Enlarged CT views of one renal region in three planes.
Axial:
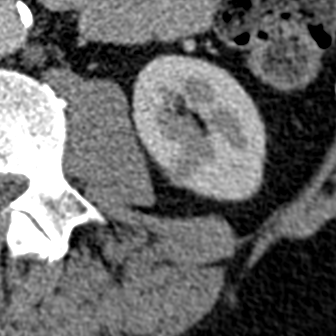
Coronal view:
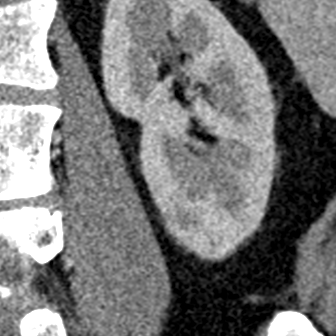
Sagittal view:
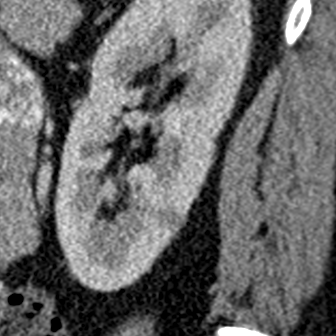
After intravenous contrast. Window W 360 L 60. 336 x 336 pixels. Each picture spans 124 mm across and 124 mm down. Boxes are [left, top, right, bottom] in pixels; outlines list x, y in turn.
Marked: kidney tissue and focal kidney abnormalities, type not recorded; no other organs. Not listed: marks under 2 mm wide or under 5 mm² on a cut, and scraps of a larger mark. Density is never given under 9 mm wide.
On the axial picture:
Left kidney tissue: outline [163, 56, 185, 56, 187, 58, 204, 60, 215, 65, 219, 69, 230, 73, 254, 104, 265, 127, 267, 136, 267, 156, 260, 186, 257, 193, 250, 199, 209, 199, 199, 193, 185, 188, 179, 183, 186, 175, 190, 166, 188, 159, 181, 155, 171, 165, 169, 171, 165, 172, 160, 169, 146, 152, 138, 135, 132, 116, 132, 91, 136, 85, 136, 80, 143, 65, 148, 60]; the slice crosses its lower third.
| Finding and side | Description | Size on this cut | Attenuation | Position |
|---|---|---|---|---|
| abnormality, left kidney | posteromedial part | 10 x 7 mm | - | outline [181, 155, 184, 157, 187, 157, 189, 159, 190, 168, 184, 179, 176, 181, 171, 178, 168, 174, 168, 170, 171, 163, 176, 157] |
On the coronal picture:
The left renal parenchyma is at [99, 0, 278, 263].
| Finding and side | Description | Size on this cut | Attenuation | Position |
|---|---|---|---|---|
| abnormality, left kidney | medial lower third | 10 x 6 mm | - | outline [171, 209, 181, 209, 185, 211, 188, 211, 189, 212, 189, 218, 192, 221, 192, 224, 188, 226, 178, 226, 176, 225, 172, 220, 167, 217, 168, 211] |
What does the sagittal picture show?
Left kidney tissue: [52, 0, 255, 294].
| Finding and side | Description | Size on this cut | Attenuation | Position |
|---|---|---|---|---|
| abnormality, left kidney | posterior lower third | 11 x 6 mm | - | outline [162, 209, 171, 209, 176, 211, 181, 217, 182, 223, 173, 227, 165, 226, 160, 220, 154, 217, 155, 213] |
Axial [166, 153, 192, 183], coronal [165, 207, 194, 228] and sagittal [152, 207, 184, 229] show the same abnormality: left kidney, posteromedial lower third, 9 x 10 x 7 mm (transverse x AP x craniocaudal).